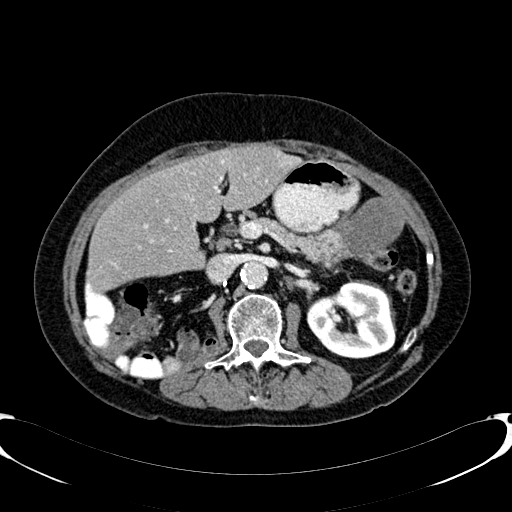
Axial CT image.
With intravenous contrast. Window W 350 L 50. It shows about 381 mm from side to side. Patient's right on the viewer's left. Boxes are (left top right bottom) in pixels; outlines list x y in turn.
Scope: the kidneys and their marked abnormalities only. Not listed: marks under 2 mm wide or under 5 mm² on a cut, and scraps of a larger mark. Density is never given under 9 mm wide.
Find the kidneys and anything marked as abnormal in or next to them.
The right kidney is absent. Left kidney tissue: outline (349 282 360 282 361 284 374 286 375 288 383 290 386 293 388 303 390 304 392 322 394 323 395 328 394 345 388 351 379 353 378 355 363 358 337 355 336 353 332 352 330 349 325 347 321 343 321 341 314 335 312 329 310 328 308 314 314 302 320 300 321 298 336 296 340 292 340 289 343 287 343 285 348 284).
No focal abnormality is marked in the left kidney on this image.